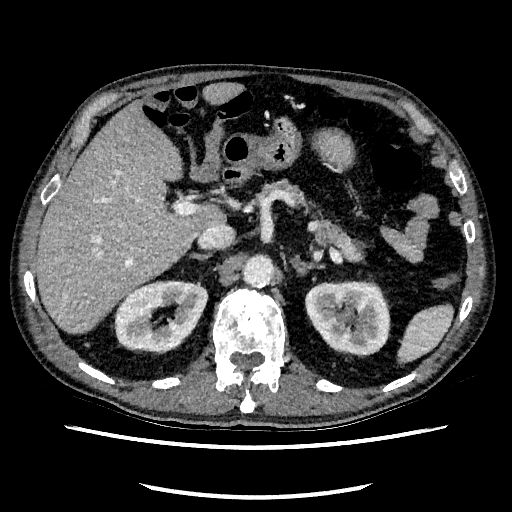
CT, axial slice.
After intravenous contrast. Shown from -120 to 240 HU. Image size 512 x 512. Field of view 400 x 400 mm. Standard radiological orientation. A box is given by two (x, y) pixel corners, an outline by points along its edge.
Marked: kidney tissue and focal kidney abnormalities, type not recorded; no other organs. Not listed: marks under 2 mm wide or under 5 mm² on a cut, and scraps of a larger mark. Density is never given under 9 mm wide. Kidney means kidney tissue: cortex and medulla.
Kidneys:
Right kidney tissue: outline (172, 280) (175, 282) (198, 284) (202, 288) (204, 288) (207, 293) (206, 306) (192, 332) (177, 347) (163, 352) (143, 351) (142, 349) (129, 349) (120, 344) (118, 336) (116, 335) (115, 316) (116, 312) (118, 311) (120, 305) (125, 300) (125, 298) (129, 294) (137, 291) (138, 289) (146, 287) (147, 285) (161, 282) (171, 282). Left kidney tissue: outline (350, 282) (375, 284) (383, 293) (384, 299) (388, 305) (388, 338) (383, 346) (378, 351) (372, 353) (371, 355) (360, 356) (355, 355) (354, 353) (340, 352) (330, 347) (326, 343) (326, 341) (321, 337) (321, 335) (317, 332) (314, 325) (312, 324) (310, 317) (307, 314) (307, 293) (316, 285) (325, 283), at the level of its upper pole.
No focal abnormality is recorded in either kidney on this cut.